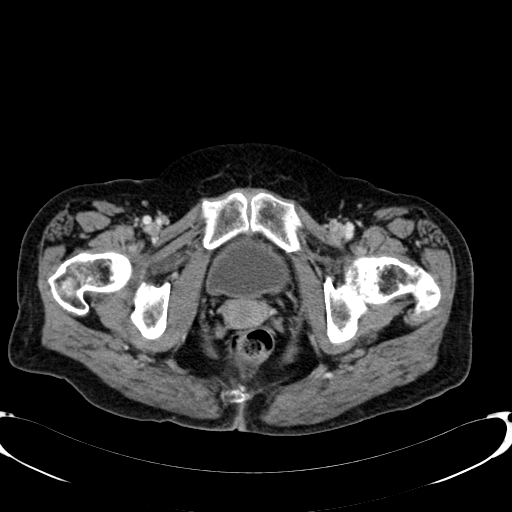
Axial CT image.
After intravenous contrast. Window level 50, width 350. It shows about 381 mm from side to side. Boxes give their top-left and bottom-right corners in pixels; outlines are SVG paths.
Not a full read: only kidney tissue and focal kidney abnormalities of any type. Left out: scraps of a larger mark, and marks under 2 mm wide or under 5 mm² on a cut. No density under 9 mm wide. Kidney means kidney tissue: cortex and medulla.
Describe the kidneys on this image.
This slice is roughly 15 cm below the level of the kidney and shows no kidney.